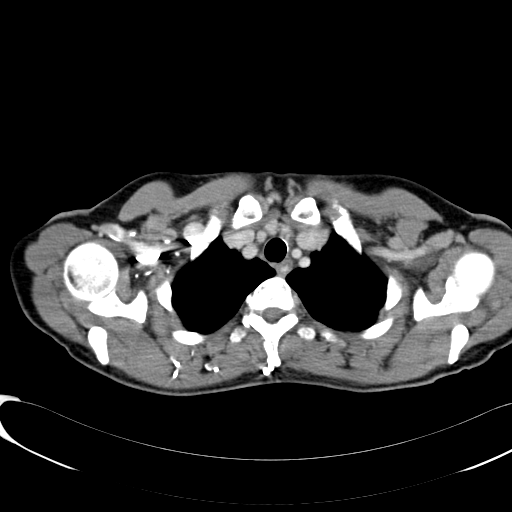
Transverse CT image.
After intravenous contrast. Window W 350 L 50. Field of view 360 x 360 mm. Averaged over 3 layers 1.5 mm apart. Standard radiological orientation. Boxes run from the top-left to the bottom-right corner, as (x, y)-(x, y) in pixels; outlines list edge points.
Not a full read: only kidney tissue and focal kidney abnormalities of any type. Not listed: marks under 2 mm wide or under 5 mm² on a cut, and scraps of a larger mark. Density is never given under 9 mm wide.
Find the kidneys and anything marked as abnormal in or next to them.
The slice lies above the level of the kidneys, by roughly 22 cm; no kidney tissue is cut.